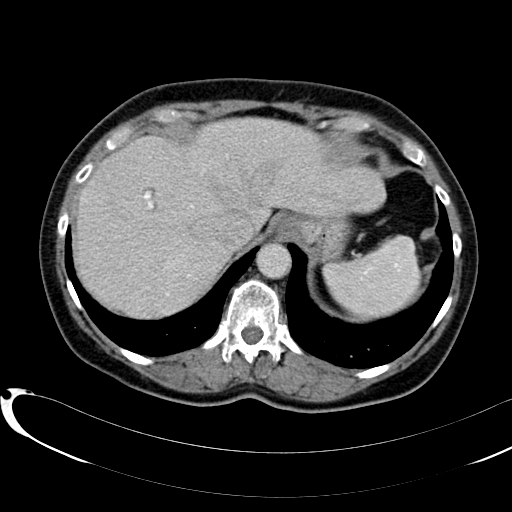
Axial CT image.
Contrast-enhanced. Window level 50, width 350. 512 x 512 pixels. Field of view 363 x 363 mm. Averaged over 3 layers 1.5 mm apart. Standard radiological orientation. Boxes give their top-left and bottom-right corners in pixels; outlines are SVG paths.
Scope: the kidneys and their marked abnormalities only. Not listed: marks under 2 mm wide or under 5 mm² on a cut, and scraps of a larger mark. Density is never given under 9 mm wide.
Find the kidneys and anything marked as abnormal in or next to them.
No kidney is on this slice, which lies about 3 cm above the level of the kidneys.